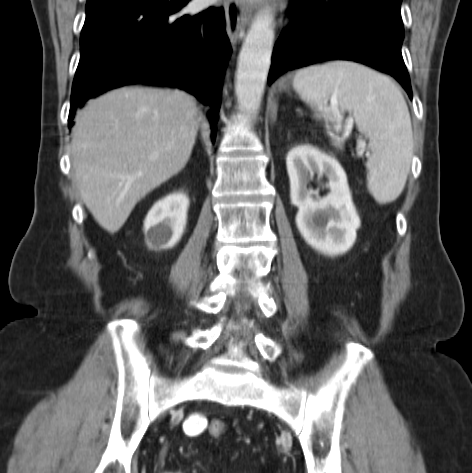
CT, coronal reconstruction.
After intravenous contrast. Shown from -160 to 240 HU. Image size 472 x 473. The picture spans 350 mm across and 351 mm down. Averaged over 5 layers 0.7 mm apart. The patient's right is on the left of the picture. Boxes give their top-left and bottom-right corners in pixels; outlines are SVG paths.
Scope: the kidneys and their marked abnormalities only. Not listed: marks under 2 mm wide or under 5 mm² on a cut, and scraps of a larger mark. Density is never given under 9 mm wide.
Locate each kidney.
Right kidney tissue: outline M179 190L183 191L187 198L189 203V212L183 234L173 246L165 247L164 245L168 243L173 235L171 227L166 223L161 222L152 227L149 230L146 236L145 223L151 206L153 204Z. Left kidney x1=284 y1=142 x2=362 y2=257.
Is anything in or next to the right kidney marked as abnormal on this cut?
Yes. The right kidney has an abnormality of 20 x 18 mm, at x1=146 y1=221 x2=174 y2=248; mean about 15 HU, near water density.
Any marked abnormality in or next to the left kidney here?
Yes. Abnormality of the left kidney, 15 x 13 mm, at x1=311 y1=212 x2=331 y2=230; about 5 HU inside, close to water in density, hypodense to the adjacent parenchyma (110 HU).